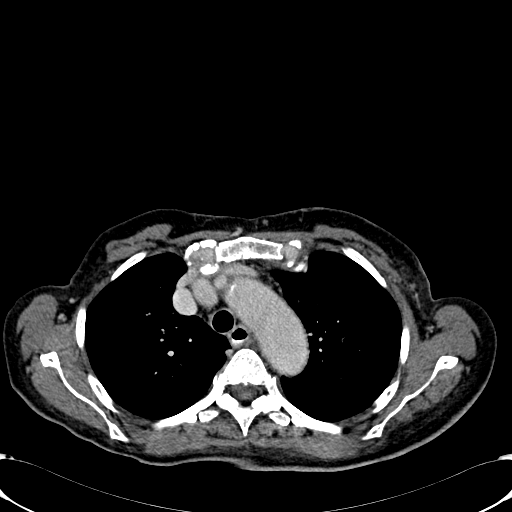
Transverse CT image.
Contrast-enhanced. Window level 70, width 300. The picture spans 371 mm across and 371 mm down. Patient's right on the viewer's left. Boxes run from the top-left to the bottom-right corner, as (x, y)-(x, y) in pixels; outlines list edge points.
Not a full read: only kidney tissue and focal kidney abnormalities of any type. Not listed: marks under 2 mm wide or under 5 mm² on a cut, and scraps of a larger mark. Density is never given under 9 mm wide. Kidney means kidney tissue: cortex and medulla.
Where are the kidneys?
The slice lies above the level of the kidneys, by roughly 23 cm; no kidney tissue is cut.
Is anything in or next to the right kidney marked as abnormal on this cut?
No.
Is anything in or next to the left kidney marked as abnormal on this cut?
No.